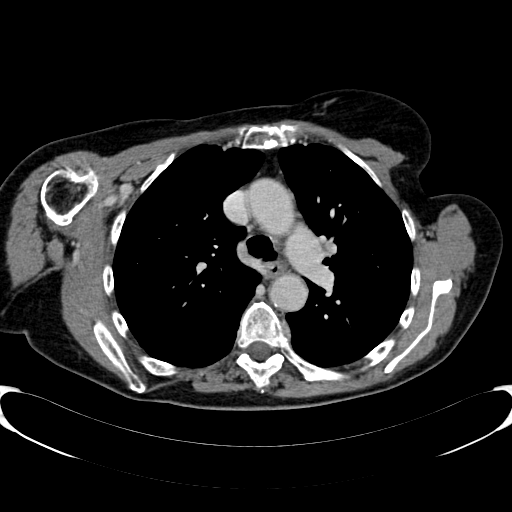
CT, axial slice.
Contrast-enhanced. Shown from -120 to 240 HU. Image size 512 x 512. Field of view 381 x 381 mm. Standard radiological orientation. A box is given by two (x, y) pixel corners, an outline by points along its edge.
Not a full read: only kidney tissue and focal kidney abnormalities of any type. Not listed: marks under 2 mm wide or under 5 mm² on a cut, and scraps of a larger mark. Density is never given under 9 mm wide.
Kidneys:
The slice lies above the level of the kidneys, by about 13 cm; no kidney tissue is cut.